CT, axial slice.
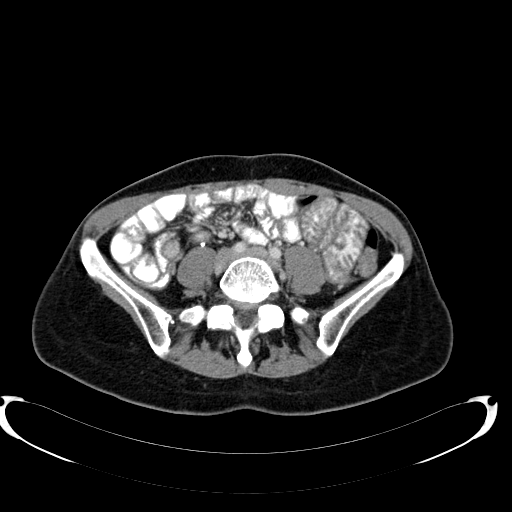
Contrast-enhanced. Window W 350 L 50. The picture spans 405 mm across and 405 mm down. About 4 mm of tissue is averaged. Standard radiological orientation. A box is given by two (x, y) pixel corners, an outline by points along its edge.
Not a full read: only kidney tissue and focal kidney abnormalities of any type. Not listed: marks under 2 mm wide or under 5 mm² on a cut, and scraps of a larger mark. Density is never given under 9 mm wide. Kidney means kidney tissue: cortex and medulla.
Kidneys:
No kidney is on this slice, which lies roughly 5 cm below the level of the kidney.